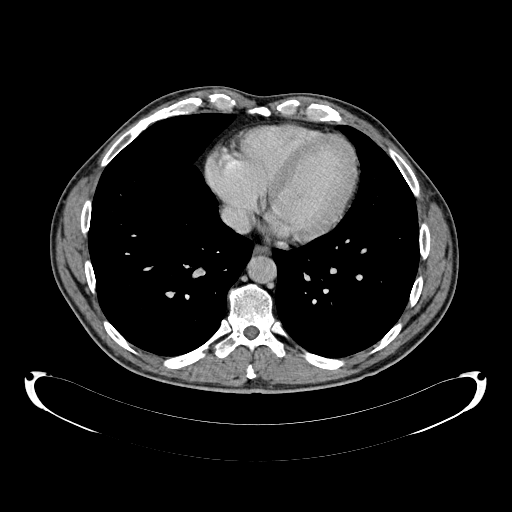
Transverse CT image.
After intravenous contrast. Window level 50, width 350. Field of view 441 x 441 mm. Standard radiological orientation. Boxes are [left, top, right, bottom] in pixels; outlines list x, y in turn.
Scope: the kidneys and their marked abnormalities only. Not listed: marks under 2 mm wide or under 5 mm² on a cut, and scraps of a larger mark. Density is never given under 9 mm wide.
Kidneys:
This slice is about 9 cm above the level of the kidneys and shows no kidney.